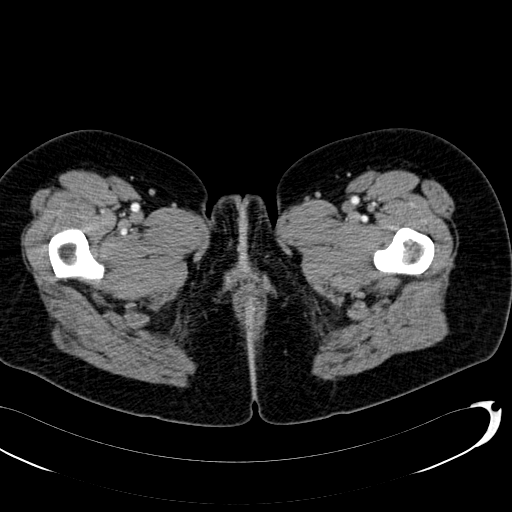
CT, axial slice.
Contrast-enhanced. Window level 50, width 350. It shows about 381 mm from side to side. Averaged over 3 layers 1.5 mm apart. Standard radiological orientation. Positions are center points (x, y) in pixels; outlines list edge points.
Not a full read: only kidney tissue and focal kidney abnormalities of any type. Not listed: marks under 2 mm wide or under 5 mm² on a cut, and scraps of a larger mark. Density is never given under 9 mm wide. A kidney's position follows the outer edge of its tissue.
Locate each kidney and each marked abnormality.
This slice is roughly 22 cm below the level of the kidneys and shows no kidney.